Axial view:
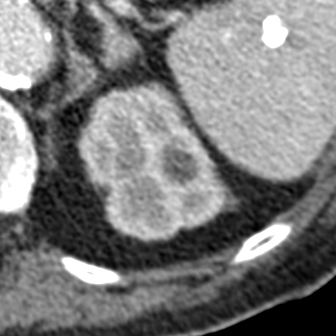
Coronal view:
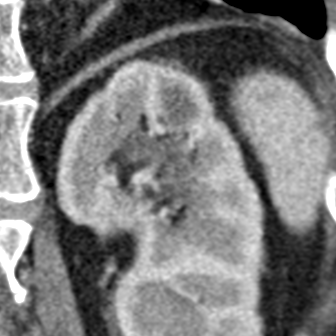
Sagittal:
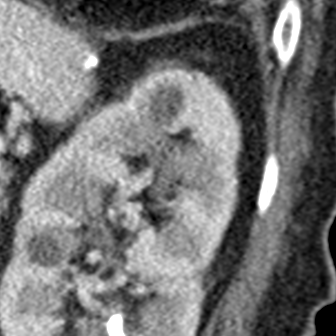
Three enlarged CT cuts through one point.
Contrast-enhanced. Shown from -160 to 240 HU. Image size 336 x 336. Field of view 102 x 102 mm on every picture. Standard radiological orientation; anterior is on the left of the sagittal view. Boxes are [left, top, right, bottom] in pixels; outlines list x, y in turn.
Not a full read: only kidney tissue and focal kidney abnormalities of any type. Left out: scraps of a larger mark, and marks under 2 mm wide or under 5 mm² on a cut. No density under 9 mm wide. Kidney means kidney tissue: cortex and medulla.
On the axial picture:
Left kidney tissue: outline [141, 86, 158, 86, 173, 98, 173, 102, 179, 109, 182, 120, 192, 129, 196, 138, 200, 141, 202, 147, 206, 149, 212, 160, 215, 173, 219, 176, 221, 191, 226, 197, 225, 207, 208, 222, 191, 225, 188, 228, 174, 232, 172, 236, 154, 240, 126, 235, 111, 223, 109, 214, 106, 211, 105, 189, 99, 187, 97, 183, 92, 182, 89, 171, 85, 168, 82, 155, 79, 153, 79, 140, 82, 138, 85, 127, 89, 124, 92, 109, 96, 107, 98, 101, 110, 97, 113, 93, 137, 90], at the level of its upper pole.
[{"finding": "focal abnormality", "kidney": "left", "site": "lateral part", "size": "14 mm", "density": "attenuation near 10 HU, hypodense to the adjacent parenchyma (115 HU)", "location": "outline [171, 143, 182, 146, 190, 151, 198, 162, 197, 177, 190, 184, 175, 186, 166, 181, 161, 171, 159, 160, 160, 151, 162, 147]"}]
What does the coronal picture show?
Left kidney tissue: outline [133, 61, 170, 61, 197, 78, 212, 102, 215, 115, 225, 126, 238, 147, 243, 167, 255, 189, 262, 214, 264, 262, 262, 280, 259, 287, 259, 311, 262, 335, 122, 335, 119, 331, 115, 312, 116, 294, 118, 286, 138, 256, 136, 233, 128, 229, 119, 229, 105, 236, 73, 222, 65, 215, 59, 200, 57, 170, 65, 134, 78, 112, 126, 64] (cut off by the picture's edge).
[{"finding": "focal abnormality", "kidney": "left", "site": "lateral upper pole", "size": "15 mm", "location": "outline [162, 86, 177, 86, 182, 88, 189, 97, 198, 105, 198, 116, 192, 123, 187, 126, 175, 126, 166, 122, 162, 118, 162, 112, 157, 97, 158, 89]"}]
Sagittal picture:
Left kidney tissue: outline [168, 64, 179, 65, 209, 78, 229, 101, 239, 131, 237, 200, 229, 222, 225, 227, 223, 238, 218, 244, 209, 264, 204, 285, 205, 292, 200, 323, 195, 335, 139, 335, 138, 314, 143, 302, 151, 298, 152, 295, 149, 293, 144, 295, 142, 293, 140, 280, 127, 268, 128, 252, 135, 237, 141, 231, 156, 229, 165, 222, 179, 196, 180, 189, 178, 181, 171, 175, 164, 160, 166, 151, 184, 147, 187, 144, 187, 136, 183, 132, 172, 135, 169, 138, 166, 149, 152, 154, 143, 153, 131, 157, 128, 160, 128, 163, 133, 170, 149, 172, 146, 183, 110, 188, 106, 192, 99, 209, 86, 219, 80, 230, 81, 249, 74, 256, 68, 275, 66, 297, 60, 312, 60, 335, 3, 335, 0, 324, 0, 287, 13, 257, 13, 244, 17, 238, 18, 224, 24, 207, 24, 197, 31, 181, 52, 156, 98, 112, 122, 100, 136, 84, 153, 70] (partly outside the picture).
[{"finding": "focal abnormality", "kidney": "left", "site": "anterior part", "size": "13 mm", "location": "outline [35, 234, 48, 234, 55, 238, 60, 247, 61, 253, 61, 265, 59, 268, 53, 269, 44, 268, 38, 265, 29, 257, 25, 248, 25, 243, 30, 236]"},
{"finding": "focal abnormality", "kidney": "left", "site": "upper pole", "size": "15 mm", "location": "outline [164, 86, 182, 87, 186, 96, 186, 108, 178, 114, 170, 125, 153, 126, 147, 123, 142, 118, 141, 107, 150, 99, 155, 89]"}]
Axial [157, 141, 200, 188], coronal [155, 84, 201, 128] and sagittal [139, 84, 189, 128] show the same focal abnormality: left kidney, lateral upper pole, 13 x 14 x 12 mm (transverse x AP x craniocaudal).